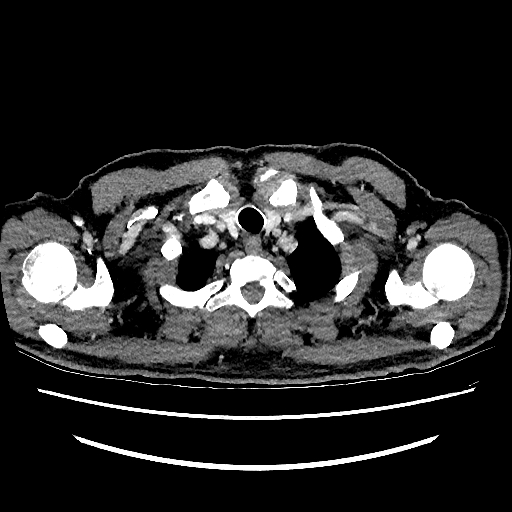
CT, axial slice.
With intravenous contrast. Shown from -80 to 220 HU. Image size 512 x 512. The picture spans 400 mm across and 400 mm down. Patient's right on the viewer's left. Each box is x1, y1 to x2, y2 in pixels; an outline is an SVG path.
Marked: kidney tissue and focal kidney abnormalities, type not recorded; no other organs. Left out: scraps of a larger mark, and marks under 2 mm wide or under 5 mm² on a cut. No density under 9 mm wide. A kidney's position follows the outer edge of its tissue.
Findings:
The slice lies above the level of the kidneys, by roughly 23 cm; no kidney tissue is cut.